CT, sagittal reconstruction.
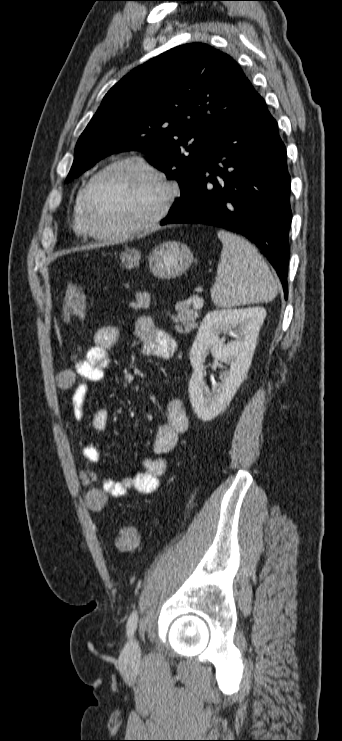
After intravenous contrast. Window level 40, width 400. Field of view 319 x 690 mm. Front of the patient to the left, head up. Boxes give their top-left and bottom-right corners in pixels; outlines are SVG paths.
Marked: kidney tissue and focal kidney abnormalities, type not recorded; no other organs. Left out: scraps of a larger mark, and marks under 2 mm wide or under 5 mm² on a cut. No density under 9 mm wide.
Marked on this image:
Left kidney tissue: outline M249 307H262L265 309L266 316L258 334L247 375L231 401L213 420L204 422L199 418L195 412L189 395V383L193 376V368L190 361V352L192 345L194 343L203 320L212 311L215 309H247Z.
The left kidney shows no marked abnormality here.